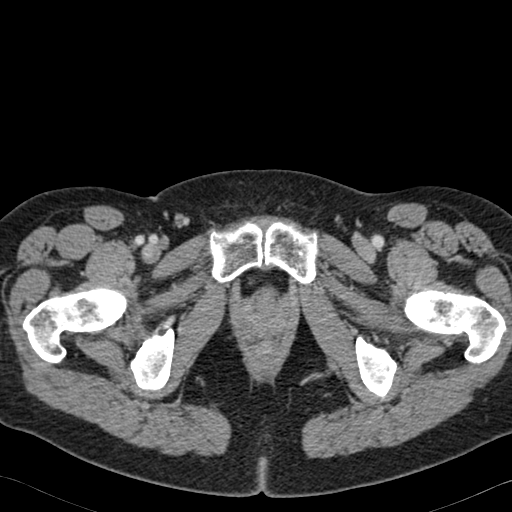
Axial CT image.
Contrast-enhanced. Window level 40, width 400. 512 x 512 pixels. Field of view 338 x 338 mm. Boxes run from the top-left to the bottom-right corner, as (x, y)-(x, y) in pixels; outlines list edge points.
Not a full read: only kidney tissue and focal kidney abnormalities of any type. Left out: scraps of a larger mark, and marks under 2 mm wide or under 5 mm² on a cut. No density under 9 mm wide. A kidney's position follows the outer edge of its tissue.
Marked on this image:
The slice lies below the level of the kidneys, by about 19 cm; no kidney tissue is cut.